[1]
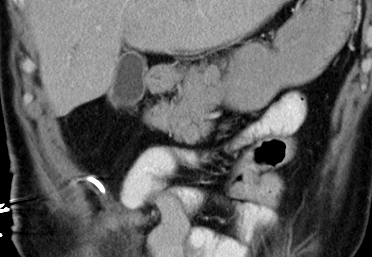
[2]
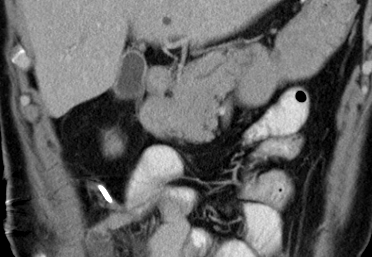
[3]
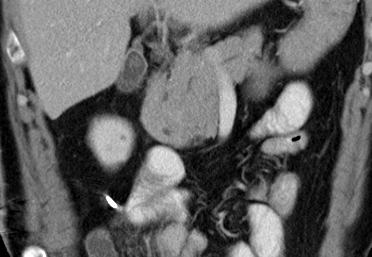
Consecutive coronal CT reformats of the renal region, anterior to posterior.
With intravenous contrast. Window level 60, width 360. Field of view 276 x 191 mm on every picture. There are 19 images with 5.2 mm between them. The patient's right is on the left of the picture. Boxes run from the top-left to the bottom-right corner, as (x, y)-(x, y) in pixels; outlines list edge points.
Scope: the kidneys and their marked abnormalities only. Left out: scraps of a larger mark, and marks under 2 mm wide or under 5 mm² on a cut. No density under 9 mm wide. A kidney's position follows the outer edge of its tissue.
The right kidney comes into view on image 2. Abnormality of the right kidney, anteromedial lower pole, 5 mm, seen on image 2, (120, 133)-(128, 142).
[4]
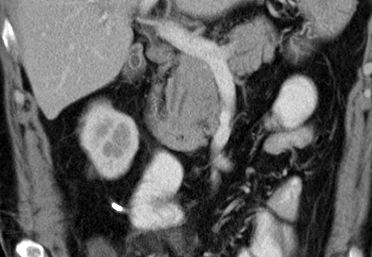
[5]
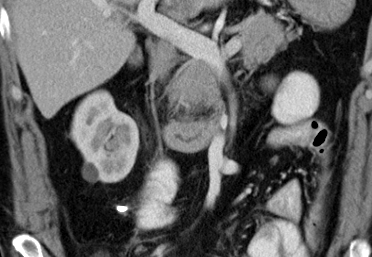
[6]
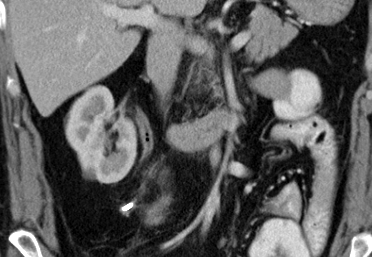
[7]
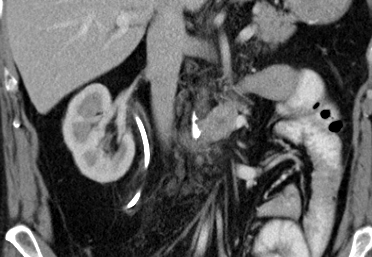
Image 7: right kidney (61, 81)-(137, 185). Abnormality of the right kidney, anterolateral lower pole, 17 mm, seen from image 4 to 6; on image 5 it is at (80, 161)-(101, 185); mean about 10 HU, near water density. Abnormality of the right kidney, anterior part, at the junction of the lower pole and interpolar region, 7 mm, on images 5 to 6, widest on image 5 at (84, 116)-(94, 127).
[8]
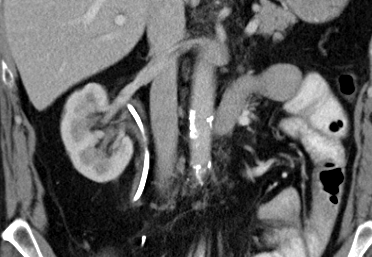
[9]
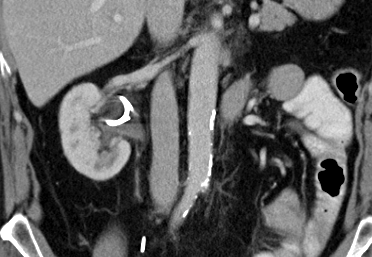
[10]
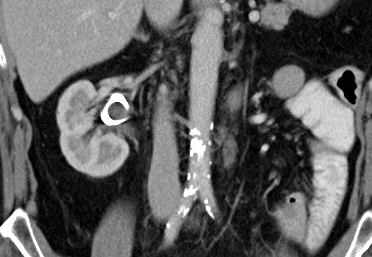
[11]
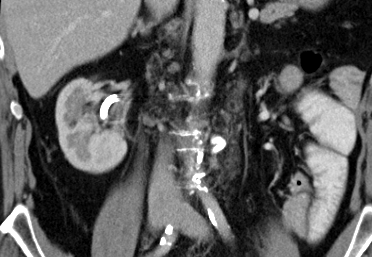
On image 11, right kidney (53, 76)-(129, 175). The right kidney has an abnormality of 7 mm, lateral interpolar region, seen from image 10 to 11; on image 11 it is at (68, 120)-(78, 130).
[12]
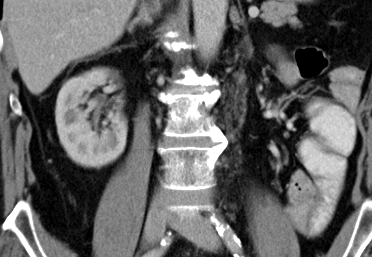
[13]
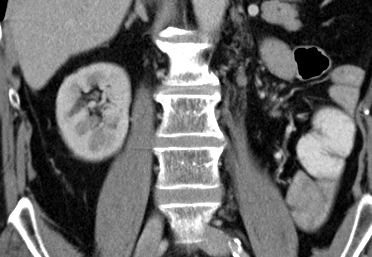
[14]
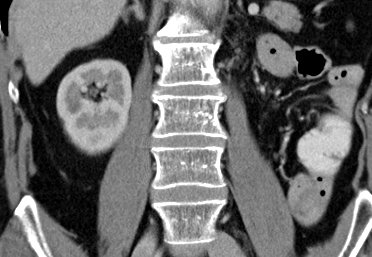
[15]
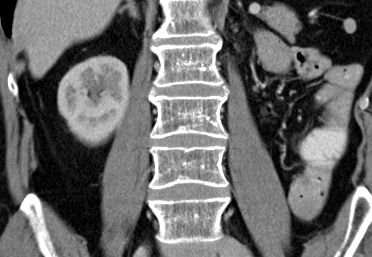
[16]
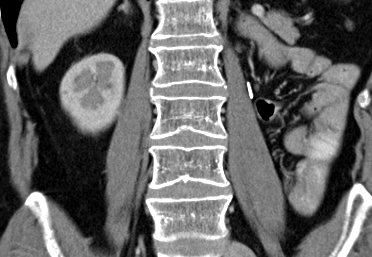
Image 14: right kidney (54, 57)-(134, 155). The right kidney has an abnormality of 10 mm, posterolateral part, at the junction of the interpolar region and upper pole, seen on image 13, (71, 100)-(86, 113).
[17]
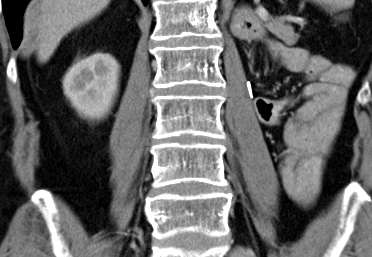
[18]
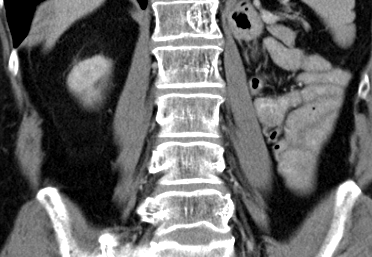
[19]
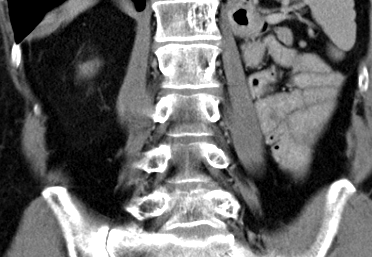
On image 18, right kidney (66, 53)-(113, 107). No abnormality is marked on images 17 to 19. The right kidney ends on image 19.
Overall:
The right kidney measures about 12 cm from pole to pole (tissue volume about 170 mL), with five marked abnormalities seen on these images.
The left kidney is absent.